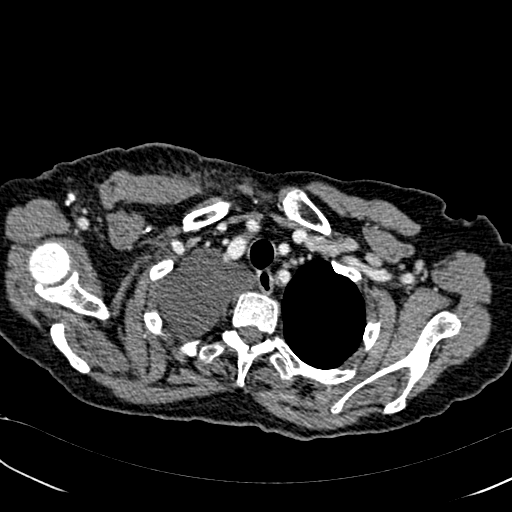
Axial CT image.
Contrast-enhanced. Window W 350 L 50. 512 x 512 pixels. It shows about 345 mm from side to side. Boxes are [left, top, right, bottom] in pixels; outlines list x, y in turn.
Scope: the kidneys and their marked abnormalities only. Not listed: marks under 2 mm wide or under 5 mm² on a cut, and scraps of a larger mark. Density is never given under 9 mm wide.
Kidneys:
The slice lies above the level of the kidney, by about 23 cm; no kidney tissue is cut.